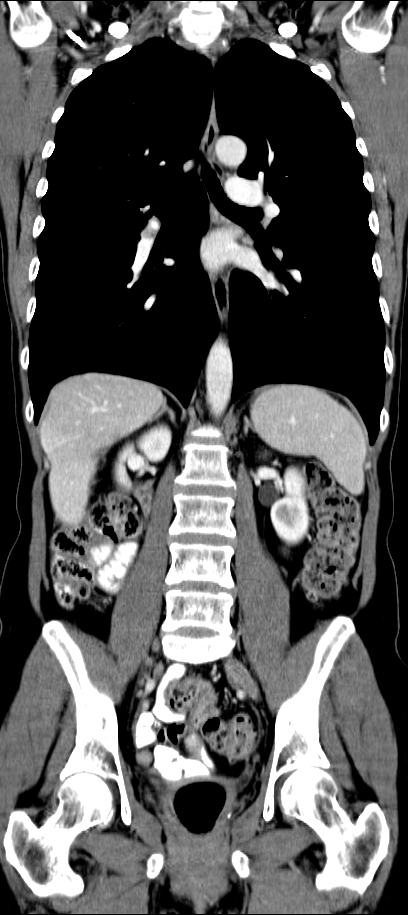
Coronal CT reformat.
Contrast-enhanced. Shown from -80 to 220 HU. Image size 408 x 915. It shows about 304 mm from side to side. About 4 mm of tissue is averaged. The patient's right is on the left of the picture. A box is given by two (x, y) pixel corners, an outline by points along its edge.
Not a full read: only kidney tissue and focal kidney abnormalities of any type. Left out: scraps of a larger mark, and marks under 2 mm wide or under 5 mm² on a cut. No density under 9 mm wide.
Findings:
Right kidney tissue: in two parts, outline (128, 445) (134, 446) (132, 452) (133, 455) (127, 460) (127, 462) (124, 465) (127, 469) (127, 474) (129, 480) (129, 485) (127, 487) (123, 487) (117, 481) (115, 473) (115, 465) (117, 462) (117, 458) (119, 456) (119, 454) and outline (152, 429) (168, 429) (171, 436) (171, 442) (165, 457) (161, 461) (158, 462) (154, 462) (149, 457) (146, 456) (139, 448) (139, 441) (141, 438). Left kidney tissue: (268, 467)-(311, 545).
No focal abnormality is marked in either kidney on this image.